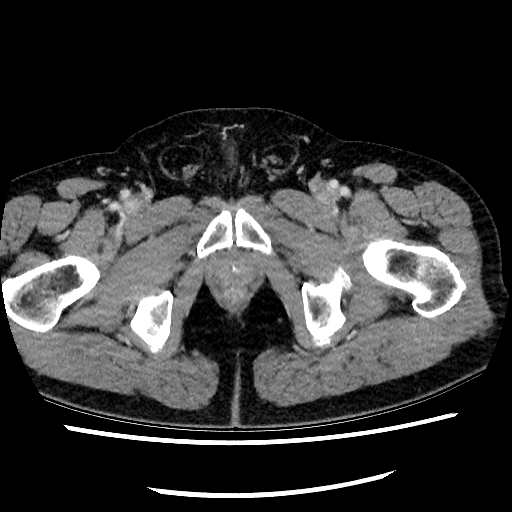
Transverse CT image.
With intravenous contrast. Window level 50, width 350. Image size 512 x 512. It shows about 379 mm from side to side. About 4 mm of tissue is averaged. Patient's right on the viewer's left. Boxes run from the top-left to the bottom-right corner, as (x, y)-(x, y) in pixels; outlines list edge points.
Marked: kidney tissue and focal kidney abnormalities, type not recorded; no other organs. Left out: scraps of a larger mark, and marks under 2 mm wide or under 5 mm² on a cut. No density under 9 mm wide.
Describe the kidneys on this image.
This slice is roughly 22 cm below the level of the kidneys and shows no kidney.